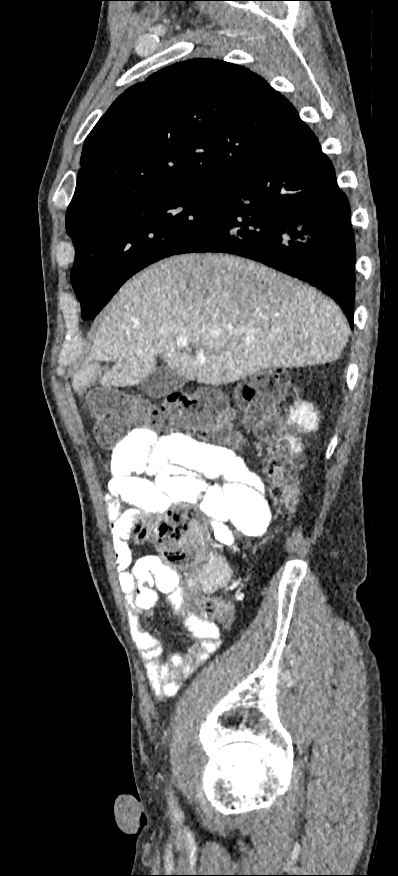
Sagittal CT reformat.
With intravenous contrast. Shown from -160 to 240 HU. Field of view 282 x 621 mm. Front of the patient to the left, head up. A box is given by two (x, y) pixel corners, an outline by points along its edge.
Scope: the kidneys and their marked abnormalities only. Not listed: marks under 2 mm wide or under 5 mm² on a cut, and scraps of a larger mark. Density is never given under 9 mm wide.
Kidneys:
The right renal parenchyma is at (282, 401)-(321, 452).
Right renal abnormality, at (288, 429)-(297, 438); seen only at its margin on this cut.